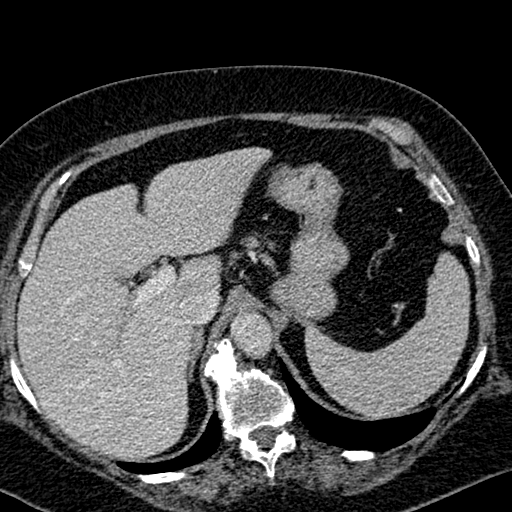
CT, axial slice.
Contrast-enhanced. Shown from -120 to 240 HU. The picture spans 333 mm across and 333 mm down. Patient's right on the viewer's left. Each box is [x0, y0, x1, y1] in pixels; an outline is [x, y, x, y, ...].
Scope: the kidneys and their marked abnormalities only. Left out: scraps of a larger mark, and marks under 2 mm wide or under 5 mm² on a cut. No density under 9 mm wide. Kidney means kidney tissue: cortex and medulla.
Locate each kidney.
The slice lies above the level of the kidneys, by less than 3 cm; no kidney tissue is cut.
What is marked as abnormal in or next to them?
None.